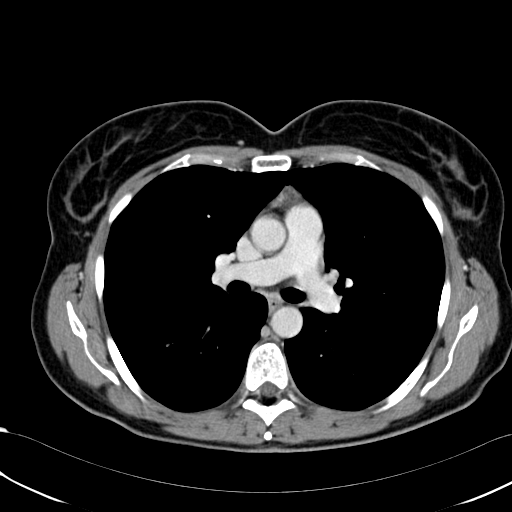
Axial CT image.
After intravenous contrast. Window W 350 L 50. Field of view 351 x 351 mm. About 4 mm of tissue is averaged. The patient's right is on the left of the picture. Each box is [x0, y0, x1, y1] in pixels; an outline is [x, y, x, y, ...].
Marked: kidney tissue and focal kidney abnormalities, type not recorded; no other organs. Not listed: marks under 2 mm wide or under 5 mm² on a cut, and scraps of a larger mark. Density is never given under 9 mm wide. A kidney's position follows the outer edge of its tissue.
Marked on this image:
No kidney is on this slice, which lies about 13 cm above the level of the kidneys.